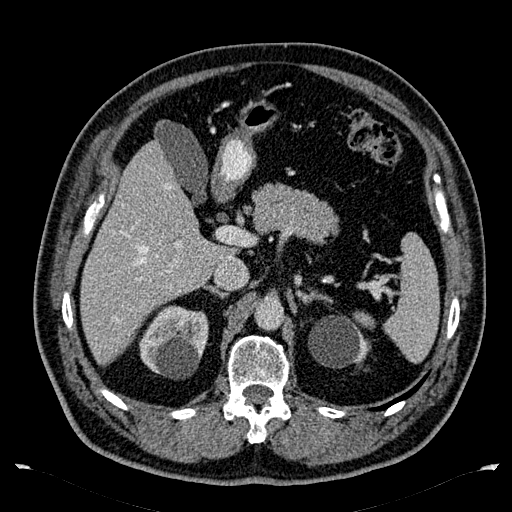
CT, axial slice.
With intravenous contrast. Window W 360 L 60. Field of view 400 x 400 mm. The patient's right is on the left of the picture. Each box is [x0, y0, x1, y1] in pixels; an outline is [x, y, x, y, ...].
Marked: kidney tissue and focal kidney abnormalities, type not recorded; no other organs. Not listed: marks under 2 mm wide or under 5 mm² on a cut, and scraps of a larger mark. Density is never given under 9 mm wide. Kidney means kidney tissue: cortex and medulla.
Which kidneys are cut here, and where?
Right kidney tissue: outline [168, 307, 182, 307, 188, 311, 204, 312, 207, 319, 207, 340, 204, 352, 202, 353, 201, 357, 198, 356, 197, 347, 183, 338, 174, 337, 162, 343, 158, 347, 155, 354, 155, 366, 162, 375, 159, 376, 152, 371, 142, 360, 140, 344, 141, 339, 145, 334, 148, 326, 154, 320, 157, 314], cut through its upper pole. Left kidney tissue: outline [352, 322, 356, 323, 360, 327, 369, 343, 369, 350, 367, 354, 359, 363, 355, 364, 354, 363, 358, 357, 360, 351, 361, 343, 359, 333, 355, 329]; the slice crosses its upper pole.
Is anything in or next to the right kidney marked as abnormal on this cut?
Yes. The right kidney has a focal abnormality of 3.6 x 3.4 cm, posterior part, outline [173, 337, 184, 338, 197, 346, 199, 366, 194, 375, 185, 380, 174, 380, 167, 377, 161, 374, 155, 367, 155, 353, 158, 346, 161, 343]; mean about 5 HU, near water density.
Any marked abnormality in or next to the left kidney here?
Yes. Focal abnormality of the left kidney, 4.4 x 4.0 cm, outline [328, 315, 344, 315, 358, 330, 361, 346, 358, 358, 353, 364, 341, 368, 329, 368, 319, 363, 311, 354, 308, 346, 308, 336, 312, 329, 311, 327, 322, 316]; mean about 5 HU, near water density, lower than the kidney tissue beside it (about 90 HU).